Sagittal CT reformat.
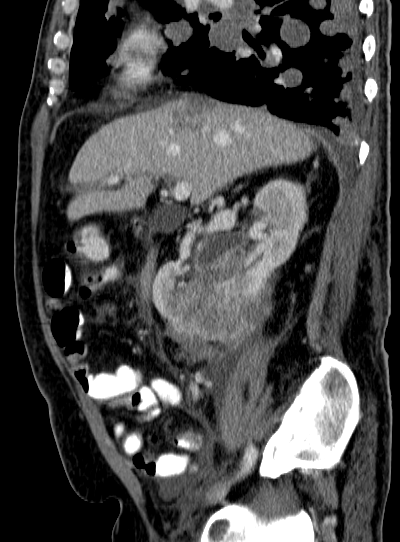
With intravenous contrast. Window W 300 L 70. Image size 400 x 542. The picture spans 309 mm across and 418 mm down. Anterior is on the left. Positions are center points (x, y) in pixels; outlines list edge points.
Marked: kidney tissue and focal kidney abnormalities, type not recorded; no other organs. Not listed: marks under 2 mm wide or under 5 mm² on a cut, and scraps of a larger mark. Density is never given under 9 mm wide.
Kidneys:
Right kidney tissue: outline (276, 177) (284, 177) (290, 181) (299, 183) (304, 187) (306, 198) (306, 222) (301, 231) (297, 245) (291, 256) (283, 267) (274, 272) (269, 277) (262, 286) (262, 289) (251, 290) (249, 288) (244, 287) (244, 276) (207, 275) (198, 278) (195, 282) (191, 282) (193, 279) (192, 277) (198, 276) (199, 274) (197, 272) (185, 272) (177, 278) (179, 284) (165, 286) (163, 290) (155, 292) (154, 299) (151, 298) (155, 274) (164, 263) (170, 260) (178, 260) (187, 263) (198, 270) (221, 271) (244, 270) (258, 262) (263, 255) (262, 246) (269, 236) (274, 217) (271, 215) (271, 212) (269, 210) (262, 211) (256, 208) (254, 206) (254, 198) (257, 192) (262, 187).
The right kidney has a focal lesion of 9.9 x 6.6 cm, outline (205, 275) (245, 276) (244, 286) (252, 290) (259, 290) (263, 283) (270, 276) (278, 276) (280, 279) (276, 283) (276, 287) (273, 289) (274, 291) (271, 293) (271, 304) (273, 305) (273, 308) (267, 313) (265, 317) (266, 322) (263, 326) (263, 329) (255, 331) (251, 333) (256, 335) (255, 340) (253, 341) (255, 345) (241, 352) (235, 357) (217, 357) (210, 361) (199, 362) (190, 358) (180, 357) (182, 353) (181, 348) (174, 344) (167, 337) (163, 329) (166, 327) (167, 322) (164, 316) (158, 311) (154, 303) (155, 299) (153, 295) (154, 292) (162, 290) (164, 286) (193, 282) (197, 278); average density 60 HU, hypodense to the adjacent parenchyma (90 HU).